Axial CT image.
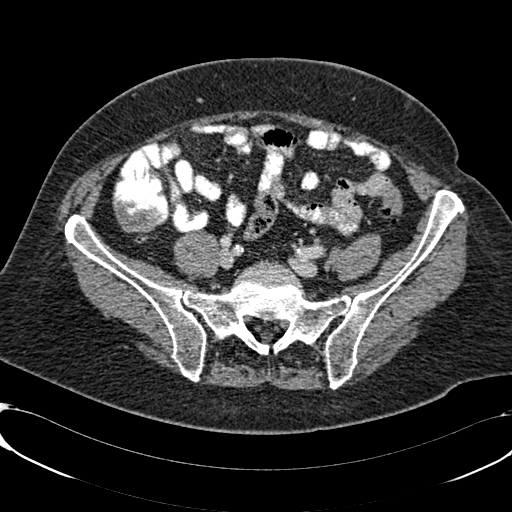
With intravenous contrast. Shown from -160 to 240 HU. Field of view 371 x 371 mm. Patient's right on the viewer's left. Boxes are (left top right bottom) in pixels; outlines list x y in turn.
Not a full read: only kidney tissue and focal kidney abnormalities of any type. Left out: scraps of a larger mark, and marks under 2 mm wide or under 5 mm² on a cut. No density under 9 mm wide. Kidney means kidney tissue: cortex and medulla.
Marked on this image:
The slice lies below the level of the kidneys, by about 6 cm; no kidney tissue is cut.